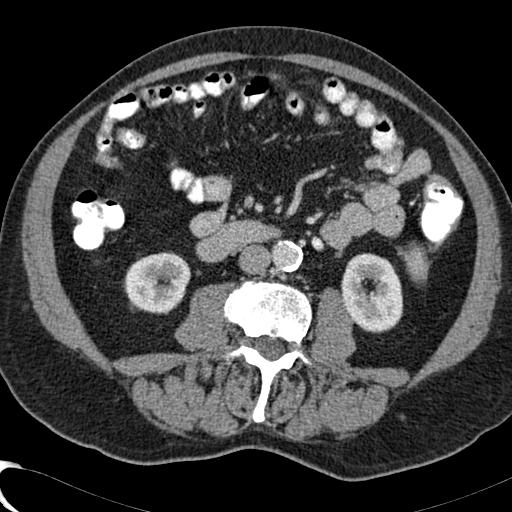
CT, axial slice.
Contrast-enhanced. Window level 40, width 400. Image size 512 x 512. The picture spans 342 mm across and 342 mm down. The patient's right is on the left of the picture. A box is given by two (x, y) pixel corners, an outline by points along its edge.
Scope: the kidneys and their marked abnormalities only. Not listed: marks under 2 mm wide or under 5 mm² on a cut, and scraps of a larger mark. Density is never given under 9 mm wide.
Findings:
Right kidney (124, 251)-(193, 315), cut through its lower third. Left kidney (339, 251)-(405, 334); the slice crosses its lower third.
No focal abnormality is recorded in either kidney on this cut.